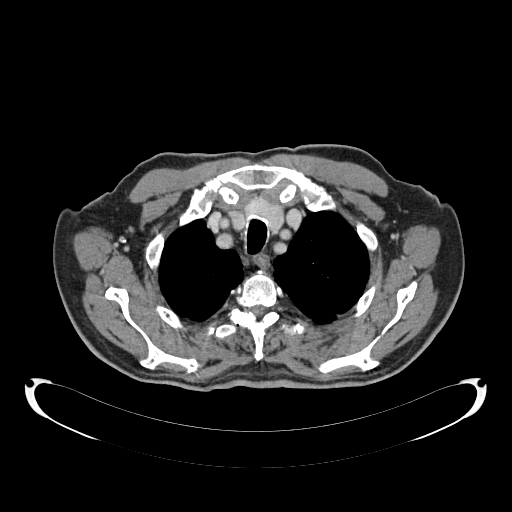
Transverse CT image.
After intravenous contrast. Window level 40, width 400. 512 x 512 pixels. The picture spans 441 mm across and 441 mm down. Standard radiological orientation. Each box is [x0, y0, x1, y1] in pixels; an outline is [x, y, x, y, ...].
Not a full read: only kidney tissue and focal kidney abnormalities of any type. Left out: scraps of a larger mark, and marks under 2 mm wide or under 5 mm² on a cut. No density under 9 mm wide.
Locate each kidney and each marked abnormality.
The slice lies above the level of the kidneys, by about 24 cm; no kidney tissue is cut.